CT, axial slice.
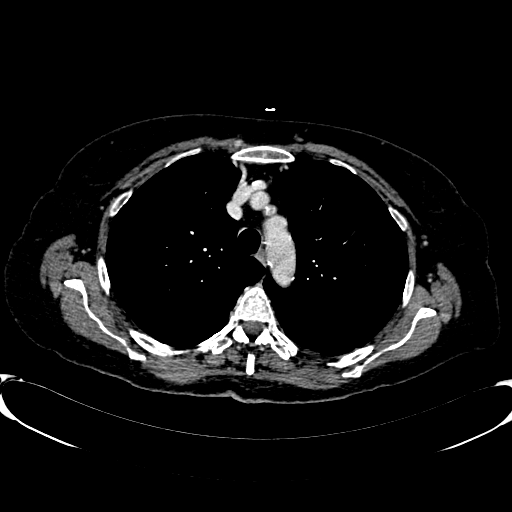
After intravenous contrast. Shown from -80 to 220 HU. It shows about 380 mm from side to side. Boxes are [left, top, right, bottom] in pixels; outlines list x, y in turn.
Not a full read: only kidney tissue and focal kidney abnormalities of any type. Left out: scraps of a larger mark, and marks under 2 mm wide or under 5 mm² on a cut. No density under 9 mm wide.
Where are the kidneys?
The slice lies above the level of the kidney, by about 23 cm; no kidney tissue is cut.
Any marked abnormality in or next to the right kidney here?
No.
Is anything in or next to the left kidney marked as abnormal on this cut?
No.